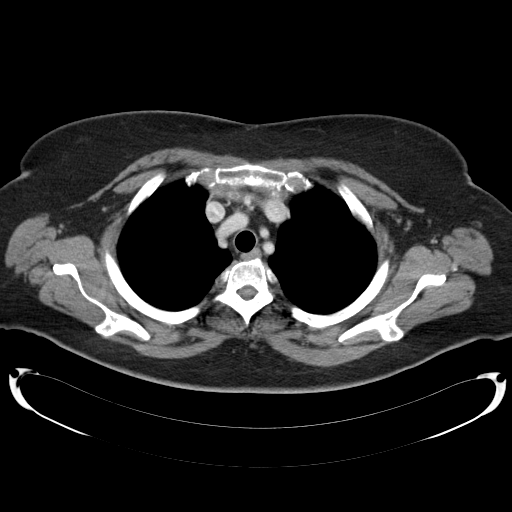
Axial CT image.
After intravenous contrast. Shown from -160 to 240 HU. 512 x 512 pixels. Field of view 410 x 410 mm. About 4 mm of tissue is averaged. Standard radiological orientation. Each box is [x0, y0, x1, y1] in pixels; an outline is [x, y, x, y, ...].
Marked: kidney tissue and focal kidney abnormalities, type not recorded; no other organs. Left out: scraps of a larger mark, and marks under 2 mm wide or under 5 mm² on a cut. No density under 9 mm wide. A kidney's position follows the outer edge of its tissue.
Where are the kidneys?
No kidney is on this slice, which lies roughly 29 cm above the level of the kidney.
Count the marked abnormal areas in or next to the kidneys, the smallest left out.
None.